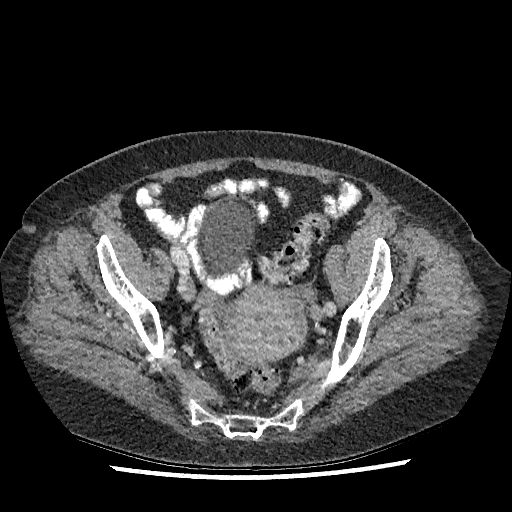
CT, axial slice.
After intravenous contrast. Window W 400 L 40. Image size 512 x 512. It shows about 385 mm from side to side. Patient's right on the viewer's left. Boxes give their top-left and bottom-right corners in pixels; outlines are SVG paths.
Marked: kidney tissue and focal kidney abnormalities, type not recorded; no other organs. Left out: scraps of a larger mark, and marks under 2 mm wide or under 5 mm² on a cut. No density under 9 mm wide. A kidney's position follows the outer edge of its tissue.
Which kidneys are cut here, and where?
This slice is about 12 cm below the level of the kidneys and shows no kidney.
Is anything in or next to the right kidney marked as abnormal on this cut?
No.
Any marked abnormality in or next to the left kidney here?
No.